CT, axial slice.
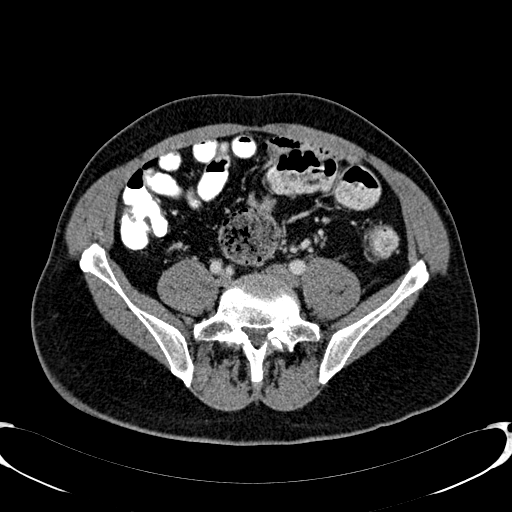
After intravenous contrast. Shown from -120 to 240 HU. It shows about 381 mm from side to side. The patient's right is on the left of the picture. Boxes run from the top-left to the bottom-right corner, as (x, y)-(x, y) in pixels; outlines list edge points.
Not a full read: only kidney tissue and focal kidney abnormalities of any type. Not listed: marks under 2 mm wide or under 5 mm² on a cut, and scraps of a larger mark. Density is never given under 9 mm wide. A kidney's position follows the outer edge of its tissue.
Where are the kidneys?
This slice is about 7 cm below the level of the kidneys and shows no kidney.
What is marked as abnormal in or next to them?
None.